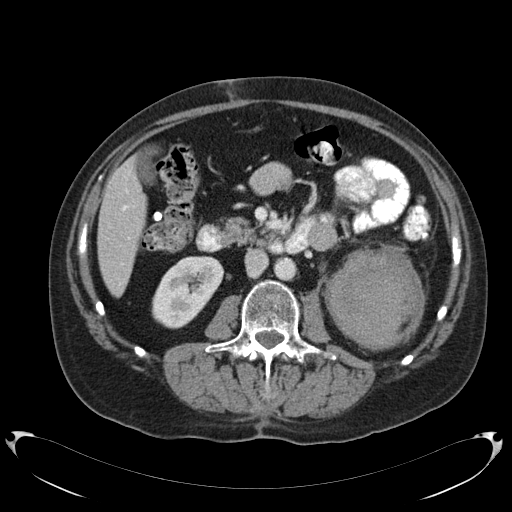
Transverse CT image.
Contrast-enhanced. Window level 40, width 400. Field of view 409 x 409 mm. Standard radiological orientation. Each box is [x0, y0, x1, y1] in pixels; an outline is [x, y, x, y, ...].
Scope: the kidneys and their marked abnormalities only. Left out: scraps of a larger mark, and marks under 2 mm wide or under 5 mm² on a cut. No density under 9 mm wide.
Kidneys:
The right renal parenchyma is at [151, 254, 226, 330]; the slice crosses its lower third. No left kidney tissue is outlined on this cut, only the focal abnormality.
82 by 76 mm focal abnormality of the left kidney, outline [384, 247, 393, 248, 401, 252, 410, 262, 414, 271, 418, 274, 419, 283, 424, 294, 423, 312, 419, 323, 412, 333, 404, 340, 400, 341, 393, 348, 371, 349, 355, 341, 346, 334, 336, 323, 328, 303, 326, 302, 326, 287, 328, 284, 328, 286, 329, 286, 336, 273, 351, 254, 360, 250, 378, 250]; mean about 60 HU.
The right kidney shows no marked focal abnormality here.